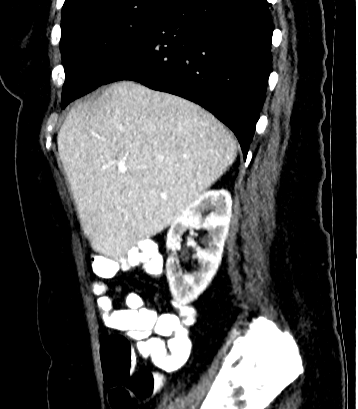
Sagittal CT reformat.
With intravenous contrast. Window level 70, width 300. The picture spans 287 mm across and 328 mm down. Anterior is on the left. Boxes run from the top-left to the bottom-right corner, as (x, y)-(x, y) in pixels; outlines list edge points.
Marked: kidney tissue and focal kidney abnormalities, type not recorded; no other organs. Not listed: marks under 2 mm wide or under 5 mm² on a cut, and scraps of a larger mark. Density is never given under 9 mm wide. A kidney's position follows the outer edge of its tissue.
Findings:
Right kidney (163, 187)-(234, 307).